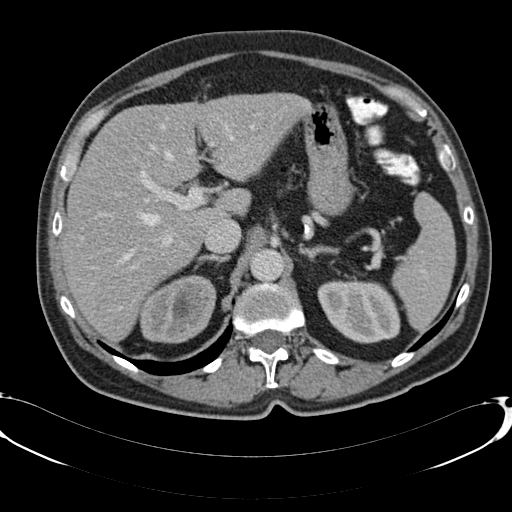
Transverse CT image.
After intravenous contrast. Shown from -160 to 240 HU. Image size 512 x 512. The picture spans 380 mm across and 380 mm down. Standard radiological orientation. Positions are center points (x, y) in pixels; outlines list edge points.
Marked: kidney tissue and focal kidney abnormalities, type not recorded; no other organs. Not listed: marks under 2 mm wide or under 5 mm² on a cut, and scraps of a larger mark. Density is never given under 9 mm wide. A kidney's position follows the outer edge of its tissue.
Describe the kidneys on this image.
Right kidney tissue: outline (190, 277) (205, 279) (214, 287) (215, 305) (205, 327) (194, 338) (186, 340) (184, 342) (185, 343) (158, 343) (151, 339) (146, 339) (145, 337) (147, 336) (144, 334) (141, 326) (141, 314) (149, 296) (160, 288) (177, 280); the slice crosses its upper pole. Left kidney tissue: outline (333, 282) (358, 282) (379, 284) (391, 296) (393, 304) (396, 307) (397, 314) (399, 315) (400, 327) (399, 333) (396, 335) (396, 337) (377, 342) (362, 343) (354, 341) (351, 338) (346, 337) (344, 334) (342, 334) (329, 321) (318, 298) (319, 288) (323, 284); the slice crosses its upper pole.
No focal lesion is recorded in either kidney on this cut.